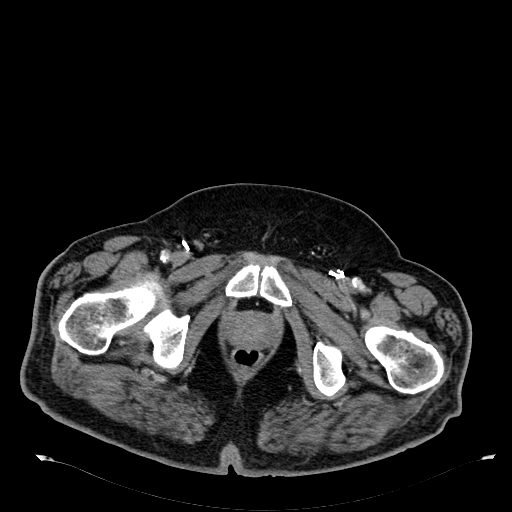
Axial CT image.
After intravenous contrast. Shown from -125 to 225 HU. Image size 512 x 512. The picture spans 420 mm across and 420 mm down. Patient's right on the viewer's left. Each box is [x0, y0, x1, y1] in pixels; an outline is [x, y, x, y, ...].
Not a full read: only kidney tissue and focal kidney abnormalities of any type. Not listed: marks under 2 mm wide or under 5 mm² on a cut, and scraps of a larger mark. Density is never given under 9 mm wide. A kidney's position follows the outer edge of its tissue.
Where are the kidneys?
This slice is roughly 22 cm below the level of the kidneys and shows no kidney.
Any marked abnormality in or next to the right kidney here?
No.
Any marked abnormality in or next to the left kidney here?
No.